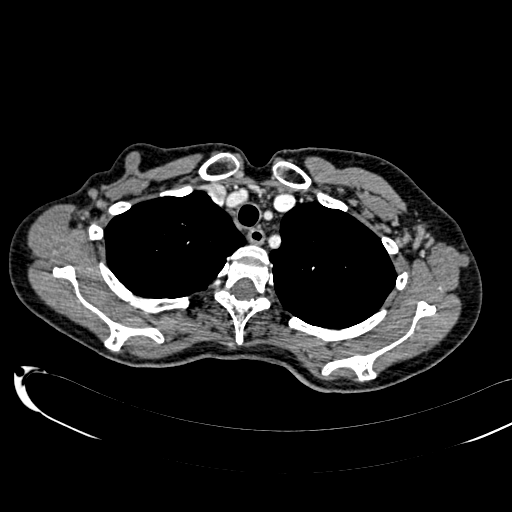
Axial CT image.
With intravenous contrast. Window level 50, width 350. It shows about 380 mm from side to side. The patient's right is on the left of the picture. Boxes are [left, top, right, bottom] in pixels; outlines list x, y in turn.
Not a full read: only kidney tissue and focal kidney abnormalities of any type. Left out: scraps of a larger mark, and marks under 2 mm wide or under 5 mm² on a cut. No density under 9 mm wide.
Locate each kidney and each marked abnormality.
No kidney is on this slice, which lies about 20 cm above the level of the kidneys.